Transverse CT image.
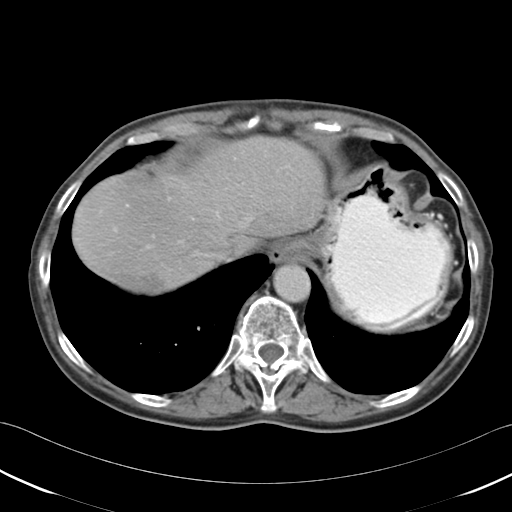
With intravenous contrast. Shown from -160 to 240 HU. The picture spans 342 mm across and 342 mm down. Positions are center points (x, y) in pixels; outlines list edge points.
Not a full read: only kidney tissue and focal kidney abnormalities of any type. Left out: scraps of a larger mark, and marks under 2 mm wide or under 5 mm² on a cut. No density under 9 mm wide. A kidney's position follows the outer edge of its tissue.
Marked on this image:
This slice is roughly 5 cm above the level of the kidneys and shows no kidney.